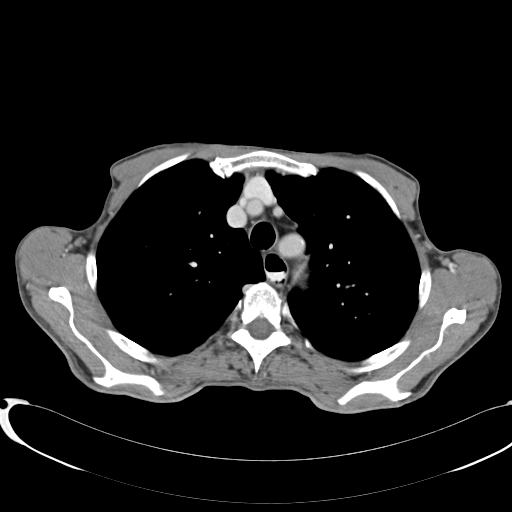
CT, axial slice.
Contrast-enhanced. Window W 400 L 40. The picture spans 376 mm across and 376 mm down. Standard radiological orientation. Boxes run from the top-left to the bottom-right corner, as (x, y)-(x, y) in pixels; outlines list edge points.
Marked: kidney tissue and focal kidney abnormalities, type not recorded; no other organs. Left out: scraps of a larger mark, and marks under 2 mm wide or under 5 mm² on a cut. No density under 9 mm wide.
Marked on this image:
This slice is about 20 cm above the level of the kidneys and shows no kidney.